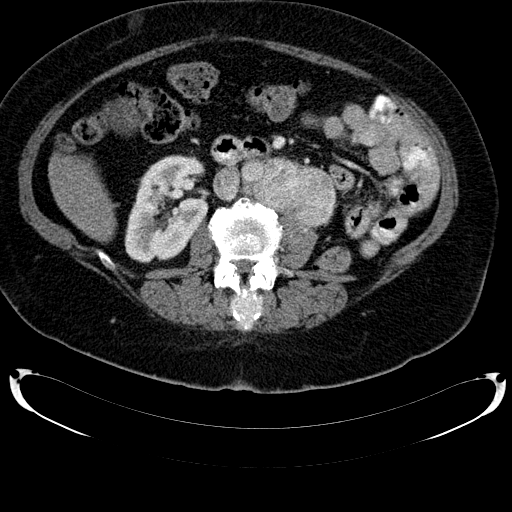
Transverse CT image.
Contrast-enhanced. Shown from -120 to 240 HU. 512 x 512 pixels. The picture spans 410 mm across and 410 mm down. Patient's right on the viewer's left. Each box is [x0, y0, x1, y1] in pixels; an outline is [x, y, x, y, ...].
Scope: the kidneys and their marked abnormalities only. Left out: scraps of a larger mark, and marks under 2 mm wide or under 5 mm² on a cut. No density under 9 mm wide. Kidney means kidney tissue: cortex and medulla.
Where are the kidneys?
Right kidney tissue: outline [181, 157, 199, 162, 203, 172, 188, 174, 181, 179, 179, 181, 179, 190, 177, 184, 176, 184, 175, 196, 175, 184, 174, 183, 171, 186, 170, 180, 169, 190, 166, 195, 165, 204, 162, 200, 156, 210, 155, 216, 159, 222, 166, 228, 169, 225, 171, 216, 171, 223, 171, 224, 174, 221, 173, 209, 175, 209, 182, 202, 187, 200, 202, 200, 207, 204, 207, 212, 202, 220, 202, 224, 194, 232, 182, 249, 172, 257, 161, 260, 155, 256, 150, 261, 141, 261, 134, 259, 128, 255, 126, 251, 125, 241, 128, 233, 128, 219, 136, 202, 140, 183, 147, 175, 144, 173, 147, 173, 157, 163, 162, 160]. The left renal fossa holds no kidney.
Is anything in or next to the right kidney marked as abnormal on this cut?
Yes. The right kidney has a focal abnormality of 8 x 7 mm, anterior part, at [150, 183, 161, 194].
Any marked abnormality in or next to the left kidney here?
No.